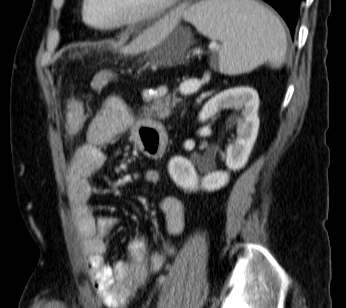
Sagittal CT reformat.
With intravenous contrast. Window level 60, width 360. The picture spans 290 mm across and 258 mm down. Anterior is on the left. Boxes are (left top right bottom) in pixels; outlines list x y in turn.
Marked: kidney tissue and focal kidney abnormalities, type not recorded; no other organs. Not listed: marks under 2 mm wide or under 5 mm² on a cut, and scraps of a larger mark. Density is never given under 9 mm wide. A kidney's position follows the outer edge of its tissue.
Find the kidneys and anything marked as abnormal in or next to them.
Left kidney tissue: outline (236 86 251 86 258 93 259 98 259 129 246 165 239 170 232 171 230 173 227 184 220 189 214 191 207 191 201 188 195 191 185 191 181 189 173 182 168 172 168 163 174 156 181 155 186 158 189 158 198 175 201 177 210 171 227 169 227 165 225 161 226 152 229 144 234 141 237 135 238 122 241 117 240 113 228 107 222 110 215 118 207 121 201 121 199 119 199 114 204 104 216 93 219 93 224 89).
- Marked area at the sinus of the left kidney, outline (215 139 219 139 220 140 219 144 222 145 215 152 216 153 214 155 215 159 213 161 216 164 216 168 214 168 212 170 199 170 196 166 197 164 195 163 195 158 194 156 199 156 205 152 206 152 202 149 209 148 210 147 209 147 212 143 212 140); as with every area marked in the sinus, lesion and collecting system are not told apart; attenuation near 5 HU, darker than the nearby kidney tissue (about 125 HU).
- Area marked in the left renal sinus, at point (227, 125); drawn on only a few slices.